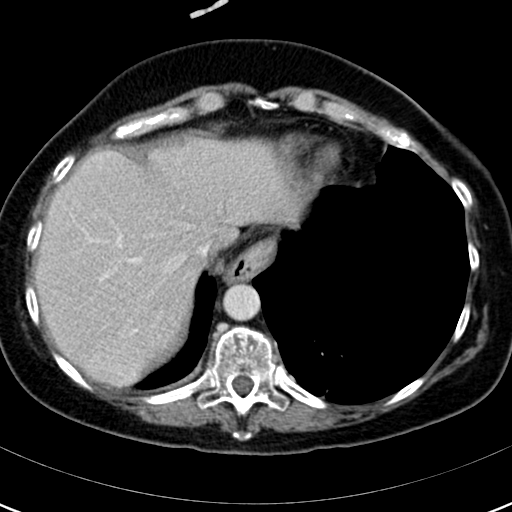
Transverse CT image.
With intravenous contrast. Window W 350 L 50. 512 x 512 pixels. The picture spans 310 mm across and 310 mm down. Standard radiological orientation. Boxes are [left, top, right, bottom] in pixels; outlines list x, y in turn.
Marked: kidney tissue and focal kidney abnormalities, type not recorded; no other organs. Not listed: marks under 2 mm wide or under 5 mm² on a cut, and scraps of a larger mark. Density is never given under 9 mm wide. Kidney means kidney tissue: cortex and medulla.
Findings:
This slice is about 4 cm above the level of the kidneys and shows no kidney.